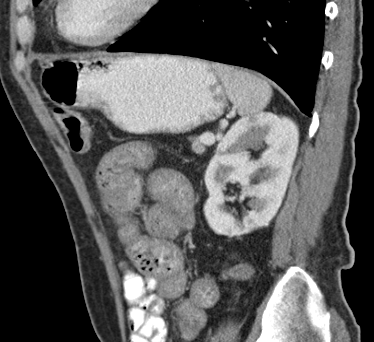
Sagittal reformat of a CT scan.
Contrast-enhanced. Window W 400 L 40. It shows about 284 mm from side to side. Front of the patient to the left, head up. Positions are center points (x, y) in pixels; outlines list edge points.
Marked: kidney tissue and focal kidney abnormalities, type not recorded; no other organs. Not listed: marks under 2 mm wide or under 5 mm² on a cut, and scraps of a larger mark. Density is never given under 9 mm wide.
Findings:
Left kidney tissue: outline (260, 113) (272, 113) (278, 116) (289, 118) (297, 125) (298, 128) (298, 151) (291, 171) (290, 180) (286, 189) (284, 199) (277, 214) (267, 226) (239, 236) (226, 236) (216, 233) (209, 225) (204, 211) (206, 201) (209, 197) (209, 193) (205, 184) (205, 174) (207, 167) (217, 150) (219, 142) (231, 127) (238, 120) (248, 116) (252, 121) (255, 121) (255, 116).
The left kidney has an abnormality of 0.6 x 0.4 cm, upper pole, at center (253, 119).